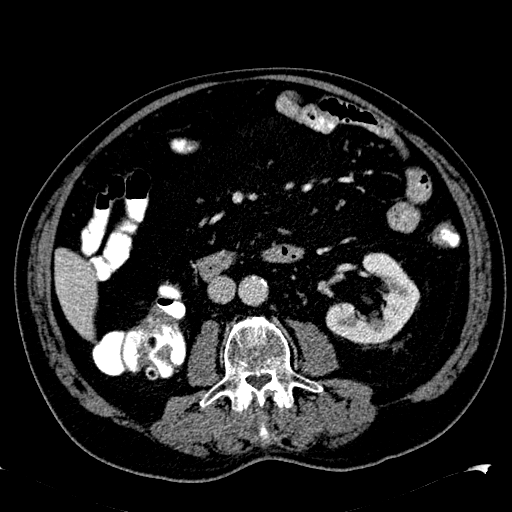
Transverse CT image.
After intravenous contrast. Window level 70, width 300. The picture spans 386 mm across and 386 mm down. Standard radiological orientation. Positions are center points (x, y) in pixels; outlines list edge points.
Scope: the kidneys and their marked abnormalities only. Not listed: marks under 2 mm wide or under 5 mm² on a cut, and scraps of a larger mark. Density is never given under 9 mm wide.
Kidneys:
The right renal fossa holds no kidney. Left kidney tissue: outline (370, 253) (385, 253) (386, 255) (390, 256) (396, 263) (398, 263) (402, 270) (413, 281) (416, 288) (418, 289) (419, 300) (418, 305) (416, 306) (414, 313) (411, 315) (409, 321) (391, 340) (383, 342) (382, 344) (358, 344) (357, 342) (350, 341) (347, 338) (342, 337) (339, 334) (334, 333) (332, 330) (330, 330) (328, 325) (326, 324) (326, 314) (328, 313) (330, 306) (337, 304) (338, 302) (349, 302) (354, 306) (355, 313) (357, 318) (358, 316) (363, 320) (369, 322) (372, 321) (374, 318) (382, 317) (383, 309) (387, 304) (386, 297) (389, 293) (389, 290) (385, 287) (383, 282) (377, 276) (370, 275) (363, 267) (363, 259), cut through its interpolar region.
The left kidney shows no marked lesion here.